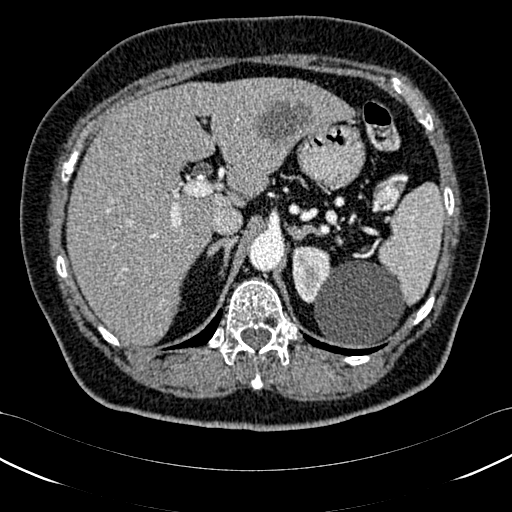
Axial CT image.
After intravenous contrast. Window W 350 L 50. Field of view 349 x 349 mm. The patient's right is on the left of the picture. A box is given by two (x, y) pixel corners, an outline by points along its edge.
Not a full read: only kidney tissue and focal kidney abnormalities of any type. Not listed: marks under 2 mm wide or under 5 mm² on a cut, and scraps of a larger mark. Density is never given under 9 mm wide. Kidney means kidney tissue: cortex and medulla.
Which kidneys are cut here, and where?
The right kidney ends at about this level. Left kidney tissue: outline (299, 249) (315, 249) (326, 253) (329, 256) (328, 268) (333, 270) (321, 288) (312, 307) (310, 301) (301, 296) (294, 283) (292, 272) (293, 252) (294, 250) (296, 251).
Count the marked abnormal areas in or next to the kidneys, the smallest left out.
One.
- 62 x 58 mm focal lesion of the left kidney, outline (352, 261) (374, 263) (380, 265) (398, 282) (400, 287) (401, 302) (404, 307) (403, 315) (390, 333) (378, 343) (370, 345) (345, 345) (330, 341) (324, 337) (315, 319) (314, 302) (328, 276) (340, 264); attenuation near 5 HU, near water density, hypodense to the adjacent parenchyma (135 HU).